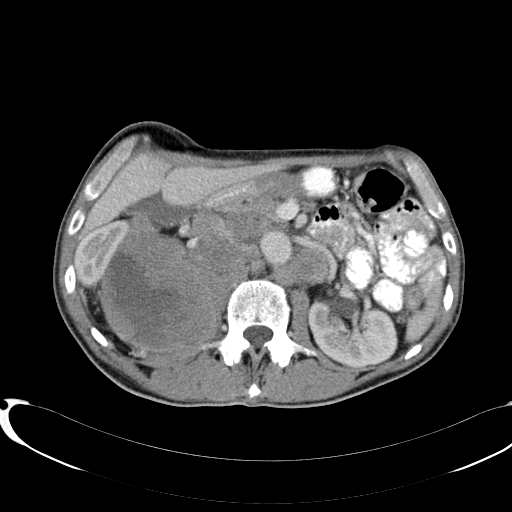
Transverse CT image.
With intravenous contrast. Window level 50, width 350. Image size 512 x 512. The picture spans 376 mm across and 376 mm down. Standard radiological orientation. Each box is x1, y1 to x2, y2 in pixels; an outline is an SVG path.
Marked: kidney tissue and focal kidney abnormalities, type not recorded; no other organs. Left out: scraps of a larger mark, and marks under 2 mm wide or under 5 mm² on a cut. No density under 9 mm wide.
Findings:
Right kidney x1=73 y1=219 x2=133 y2=288. Left kidney x1=307 y1=301 x2=400 y2=370, cut through its middle third.
No focal lesion is recorded in either kidney on this cut.